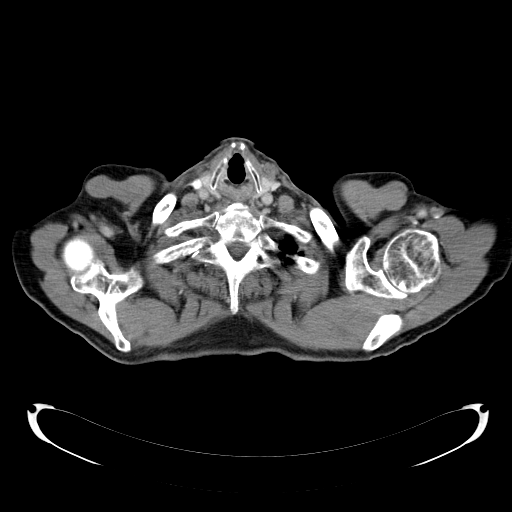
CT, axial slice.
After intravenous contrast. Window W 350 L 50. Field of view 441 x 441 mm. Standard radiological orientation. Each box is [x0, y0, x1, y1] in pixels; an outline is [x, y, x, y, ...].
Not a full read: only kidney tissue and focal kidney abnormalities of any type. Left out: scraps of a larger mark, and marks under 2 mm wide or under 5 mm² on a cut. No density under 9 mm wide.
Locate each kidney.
The slice lies above the level of the kidneys, by roughly 27 cm; no kidney tissue is cut.
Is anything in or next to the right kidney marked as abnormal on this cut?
No.
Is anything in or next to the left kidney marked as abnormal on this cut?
No.